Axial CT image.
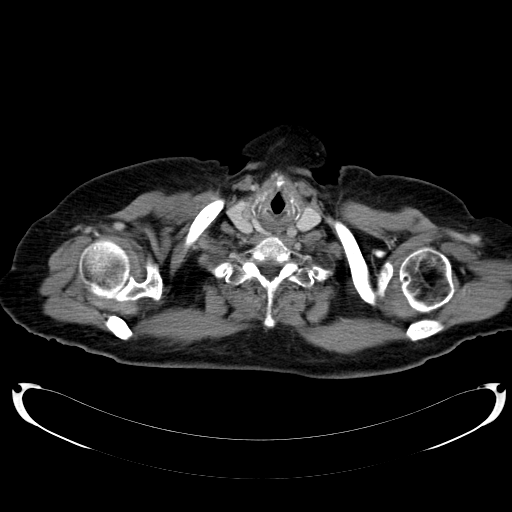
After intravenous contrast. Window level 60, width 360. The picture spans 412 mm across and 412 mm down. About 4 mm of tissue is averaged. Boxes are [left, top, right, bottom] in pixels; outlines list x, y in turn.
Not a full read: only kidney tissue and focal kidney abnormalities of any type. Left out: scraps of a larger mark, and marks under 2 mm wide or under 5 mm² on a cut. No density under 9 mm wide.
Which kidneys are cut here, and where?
The slice lies above the level of the kidneys, by about 25 cm; no kidney tissue is cut.
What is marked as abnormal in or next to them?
None.